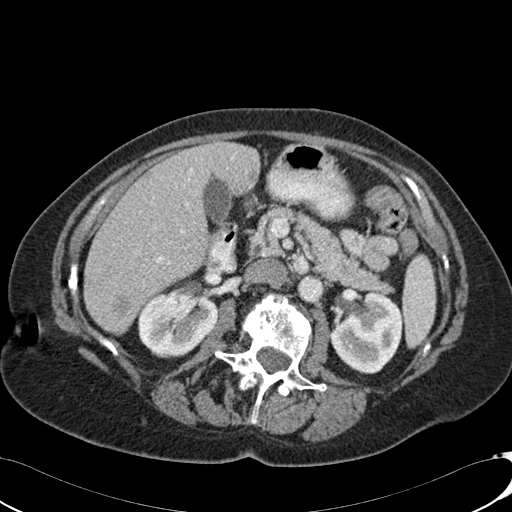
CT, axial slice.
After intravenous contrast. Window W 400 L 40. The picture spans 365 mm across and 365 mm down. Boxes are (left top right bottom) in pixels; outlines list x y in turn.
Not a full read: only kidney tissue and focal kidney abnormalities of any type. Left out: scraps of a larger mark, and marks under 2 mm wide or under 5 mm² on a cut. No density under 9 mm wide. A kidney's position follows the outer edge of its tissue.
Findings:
Right kidney tissue: (137 291 219 358), cut through its interpolar region. Left kidney tissue: (329 291 405 375), cut through its interpolar region.
No focal abnormality is marked in either kidney on this image.